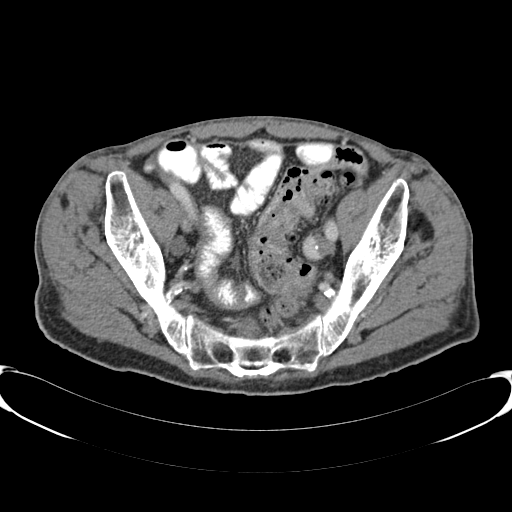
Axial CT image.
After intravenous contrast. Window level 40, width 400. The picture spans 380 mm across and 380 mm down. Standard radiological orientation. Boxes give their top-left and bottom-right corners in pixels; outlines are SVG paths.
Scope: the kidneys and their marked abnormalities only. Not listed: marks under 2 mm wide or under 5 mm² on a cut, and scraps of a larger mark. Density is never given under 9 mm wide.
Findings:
No kidney is on this slice, which lies about 14 cm below the level of the kidneys.